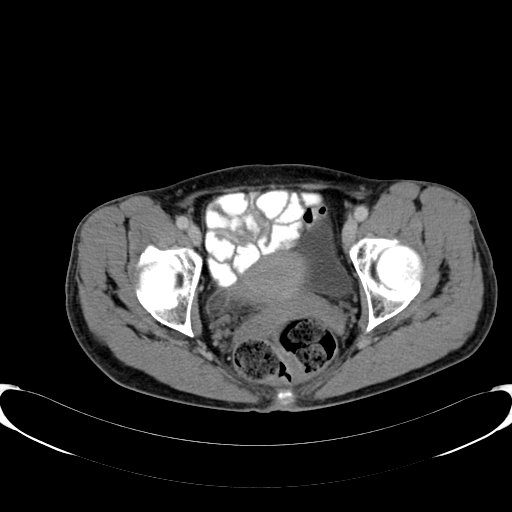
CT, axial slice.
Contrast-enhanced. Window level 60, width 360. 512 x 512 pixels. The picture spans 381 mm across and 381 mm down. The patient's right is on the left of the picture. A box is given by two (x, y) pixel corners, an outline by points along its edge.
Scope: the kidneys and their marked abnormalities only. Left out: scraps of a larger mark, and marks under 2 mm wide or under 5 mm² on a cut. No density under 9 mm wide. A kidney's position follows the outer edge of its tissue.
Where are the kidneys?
The slice lies below the level of the kidneys, by roughly 12 cm; no kidney tissue is cut.
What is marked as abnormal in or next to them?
None.